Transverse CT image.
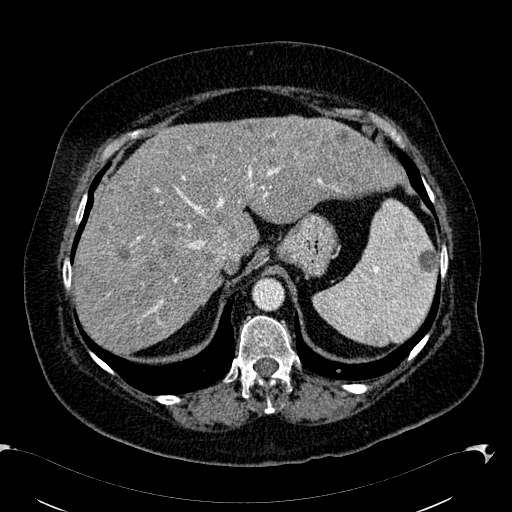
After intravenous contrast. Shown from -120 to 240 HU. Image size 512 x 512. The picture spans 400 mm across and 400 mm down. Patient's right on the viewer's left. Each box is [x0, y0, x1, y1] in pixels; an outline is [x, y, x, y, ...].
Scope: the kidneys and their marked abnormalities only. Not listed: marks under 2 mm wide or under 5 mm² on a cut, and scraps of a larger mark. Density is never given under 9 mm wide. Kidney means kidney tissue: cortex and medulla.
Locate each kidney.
No kidney is on this slice, which lies less than 3 cm above the level of the kidneys.
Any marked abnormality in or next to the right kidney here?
No.
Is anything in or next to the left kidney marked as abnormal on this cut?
No.